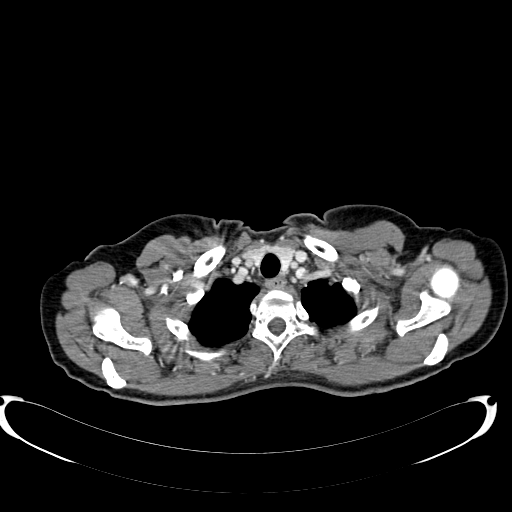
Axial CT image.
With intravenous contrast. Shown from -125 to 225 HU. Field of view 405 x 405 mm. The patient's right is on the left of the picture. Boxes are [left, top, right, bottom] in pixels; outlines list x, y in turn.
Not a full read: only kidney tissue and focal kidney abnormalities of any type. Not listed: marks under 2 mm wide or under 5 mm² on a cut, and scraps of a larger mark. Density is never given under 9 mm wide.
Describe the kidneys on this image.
The slice lies above the level of the kidney, by roughly 25 cm; no kidney tissue is cut.